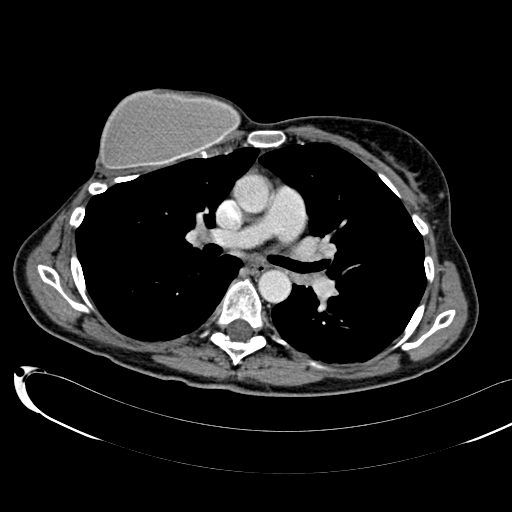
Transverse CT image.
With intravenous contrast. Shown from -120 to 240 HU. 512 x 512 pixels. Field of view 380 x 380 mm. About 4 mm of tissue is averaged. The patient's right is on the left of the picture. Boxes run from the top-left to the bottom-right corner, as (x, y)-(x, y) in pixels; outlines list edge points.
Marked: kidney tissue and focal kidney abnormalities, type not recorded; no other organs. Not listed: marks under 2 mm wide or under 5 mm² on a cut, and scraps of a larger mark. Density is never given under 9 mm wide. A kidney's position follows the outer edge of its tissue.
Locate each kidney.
This slice is roughly 13 cm above the level of the kidneys and shows no kidney.
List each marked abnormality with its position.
None.